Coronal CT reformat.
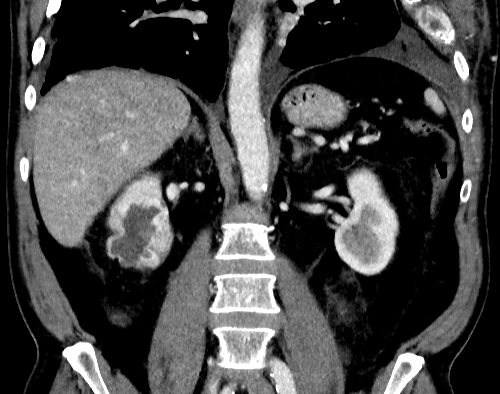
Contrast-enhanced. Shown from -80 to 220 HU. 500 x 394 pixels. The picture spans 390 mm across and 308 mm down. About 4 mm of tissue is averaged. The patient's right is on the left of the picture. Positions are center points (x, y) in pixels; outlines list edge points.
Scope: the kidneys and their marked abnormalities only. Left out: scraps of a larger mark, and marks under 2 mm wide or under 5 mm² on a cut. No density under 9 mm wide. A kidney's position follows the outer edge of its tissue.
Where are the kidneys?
Right kidney tissue: outline (144, 175) (159, 175) (161, 201) (162, 204) (169, 211) (170, 225) (173, 229) (170, 236) (172, 244) (164, 260) (155, 267) (139, 266) (136, 262) (141, 259) (150, 257) (148, 254) (145, 252) (145, 248) (148, 244) (151, 234) (155, 230) (155, 228) (151, 225) (151, 221) (152, 217) (158, 212) (158, 211) (153, 206) (144, 208) (138, 205) (132, 205) (123, 221) (123, 227) (125, 230) (124, 234) (120, 239) (114, 240) (112, 243) (112, 255) (109, 254) (107, 249) (107, 240) (111, 235) (109, 221) (109, 213) (111, 207) (121, 193) (131, 183). Left kidney tissue: outline (359, 170) (371, 171) (377, 177) (385, 196) (388, 198) (390, 204) (394, 208) (399, 224) (395, 250) (392, 259) (379, 274) (372, 276) (366, 276) (357, 273) (349, 267) (340, 258) (335, 248) (335, 231) (340, 224) (349, 216) (354, 205) (353, 200) (348, 191) (348, 177) (353, 172).
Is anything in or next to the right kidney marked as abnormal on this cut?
Yes. Focal abnormality of the right kidney, 51 x 32 mm, outline (133, 204) (145, 208) (154, 206) (159, 212) (152, 218) (151, 224) (155, 226) (155, 231) (152, 234) (150, 241) (145, 249) (150, 258) (137, 261) (135, 263) (138, 266) (125, 266) (120, 258) (116, 258) (112, 254) (111, 247) (113, 240) (119, 239) (124, 233) (123, 219) (126, 216) (130, 206); about 30 HU inside, lower than the kidney tissue beside it (about 140 HU). Right renal focal abnormality, at center (163, 204); under 5 mm on this cut.
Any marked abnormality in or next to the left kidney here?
No. The left kidney shows no marked focal abnormality here.